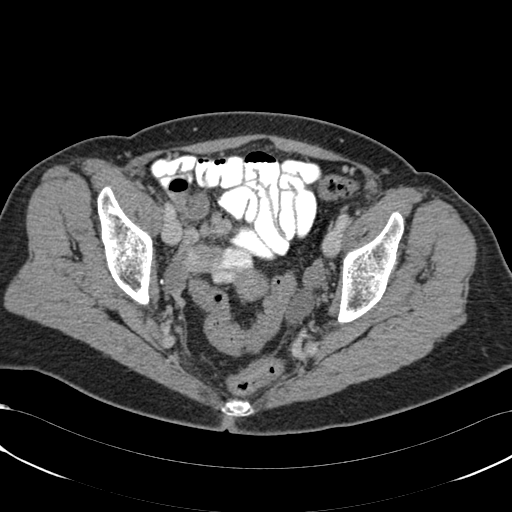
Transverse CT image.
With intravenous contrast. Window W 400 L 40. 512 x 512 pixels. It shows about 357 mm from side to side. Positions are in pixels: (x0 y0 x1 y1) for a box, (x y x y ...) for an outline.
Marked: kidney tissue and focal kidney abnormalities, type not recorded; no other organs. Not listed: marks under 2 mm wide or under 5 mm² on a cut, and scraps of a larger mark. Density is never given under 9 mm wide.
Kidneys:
No kidney is on this slice, which lies about 10 cm below the level of the kidneys.